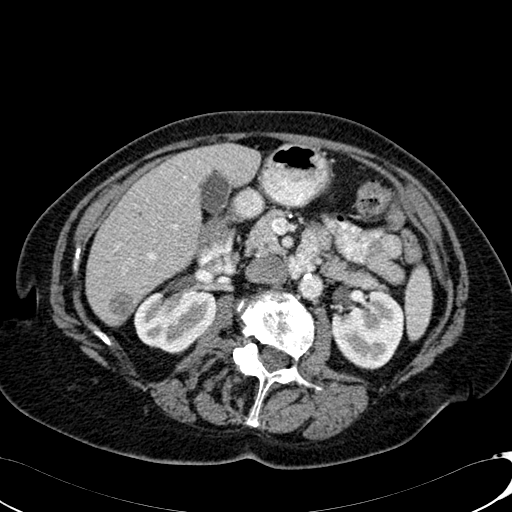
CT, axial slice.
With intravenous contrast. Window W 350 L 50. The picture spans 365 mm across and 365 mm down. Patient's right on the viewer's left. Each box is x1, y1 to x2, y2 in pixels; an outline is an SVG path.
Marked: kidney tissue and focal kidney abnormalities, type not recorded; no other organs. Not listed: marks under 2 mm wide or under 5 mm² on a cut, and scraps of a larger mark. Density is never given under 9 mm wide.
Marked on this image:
Right kidney x1=133 y1=289 x2=218 y2=354, at the level of its middle third. Left kidney tissue: x1=332 y1=290 x2=406 y2=371, cut through its middle third.
No focal lesion is recorded in either kidney on this cut.